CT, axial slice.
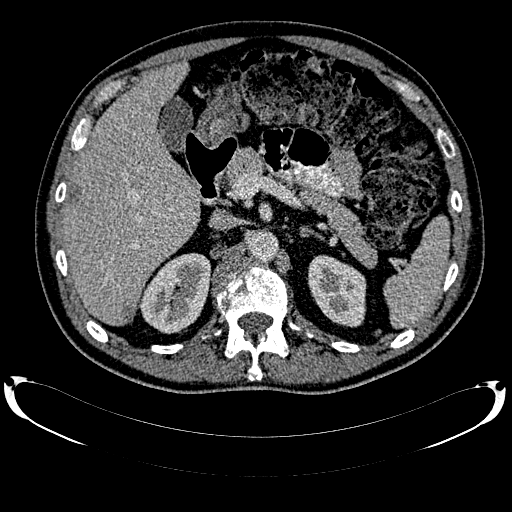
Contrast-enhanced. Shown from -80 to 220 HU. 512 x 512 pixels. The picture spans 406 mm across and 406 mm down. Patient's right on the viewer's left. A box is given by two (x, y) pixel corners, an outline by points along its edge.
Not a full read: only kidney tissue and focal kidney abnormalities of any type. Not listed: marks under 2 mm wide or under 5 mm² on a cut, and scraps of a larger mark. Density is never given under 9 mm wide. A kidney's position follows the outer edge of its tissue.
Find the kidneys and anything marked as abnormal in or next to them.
Right kidney tissue: outline (186, 254) (201, 254) (209, 260) (211, 265) (211, 279) (203, 308) (194, 323) (189, 325) (180, 332) (158, 332) (155, 328) (147, 323) (143, 316) (143, 298) (150, 282) (157, 273) (170, 261), cut through its upper third. Left kidney tissue: outline (319, 255) (325, 255) (337, 259) (353, 267) (363, 275) (365, 280) (365, 314) (361, 324) (358, 326) (353, 327) (347, 326) (345, 324) (337, 324) (324, 313) (315, 299) (309, 285) (309, 267) (311, 265) (312, 260), at the level of its upper third.
No lesion is recorded in either kidney on this cut.